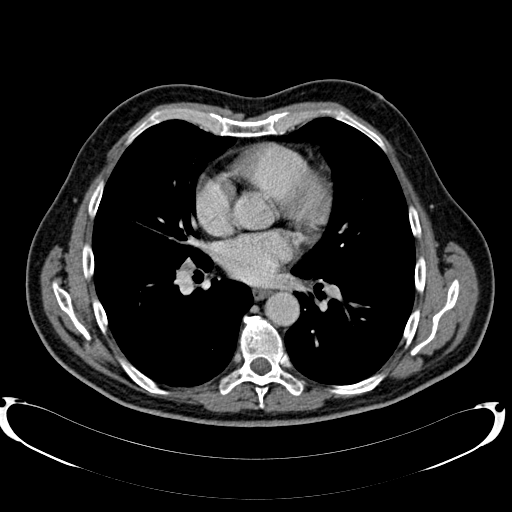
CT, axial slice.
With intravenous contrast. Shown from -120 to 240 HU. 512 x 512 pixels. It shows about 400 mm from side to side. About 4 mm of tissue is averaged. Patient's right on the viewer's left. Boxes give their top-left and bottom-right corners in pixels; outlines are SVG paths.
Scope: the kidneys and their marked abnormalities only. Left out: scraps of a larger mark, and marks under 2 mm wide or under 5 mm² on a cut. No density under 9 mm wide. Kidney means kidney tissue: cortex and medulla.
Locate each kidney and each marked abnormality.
No kidney is on this slice, which lies roughly 10 cm above the level of the kidneys.